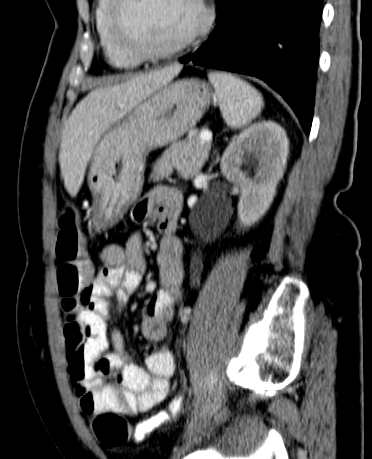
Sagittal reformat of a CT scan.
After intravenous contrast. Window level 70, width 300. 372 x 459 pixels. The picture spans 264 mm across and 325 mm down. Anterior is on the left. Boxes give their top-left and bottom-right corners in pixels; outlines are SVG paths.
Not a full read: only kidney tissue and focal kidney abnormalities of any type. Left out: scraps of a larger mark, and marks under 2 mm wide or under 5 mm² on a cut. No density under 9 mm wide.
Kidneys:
Left kidney tissue: x1=218 y1=119 x2=291 y2=231.
The left kidney shows no marked focal abnormality here.